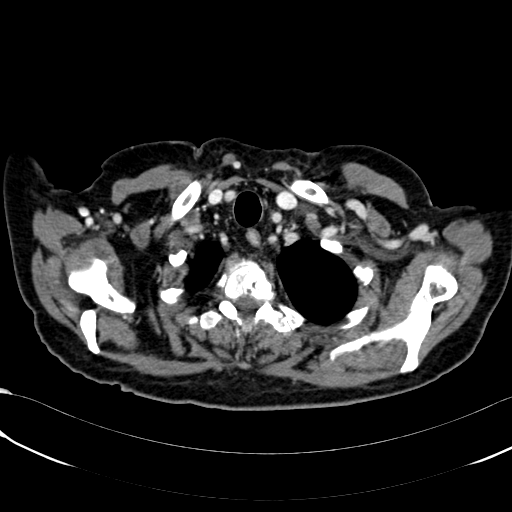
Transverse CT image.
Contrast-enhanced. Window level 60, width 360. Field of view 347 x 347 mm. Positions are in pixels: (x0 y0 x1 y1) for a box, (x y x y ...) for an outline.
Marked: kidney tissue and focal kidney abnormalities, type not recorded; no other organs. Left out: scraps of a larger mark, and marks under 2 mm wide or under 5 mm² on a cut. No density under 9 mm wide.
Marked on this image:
This slice is roughly 21 cm above the level of the kidneys and shows no kidney.